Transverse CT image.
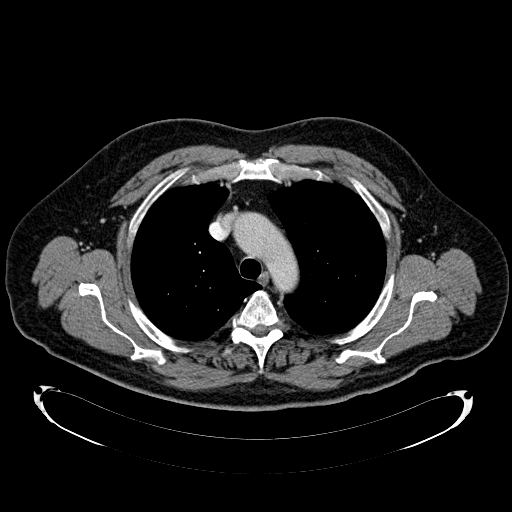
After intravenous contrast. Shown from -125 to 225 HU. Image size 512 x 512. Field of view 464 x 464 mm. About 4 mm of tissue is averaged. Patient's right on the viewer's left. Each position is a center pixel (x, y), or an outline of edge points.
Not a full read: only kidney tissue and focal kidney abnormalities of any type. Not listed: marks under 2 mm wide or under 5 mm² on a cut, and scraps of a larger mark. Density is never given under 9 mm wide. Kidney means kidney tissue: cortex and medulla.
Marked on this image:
No kidney is on this slice, which lies roughly 22 cm above the level of the kidneys.